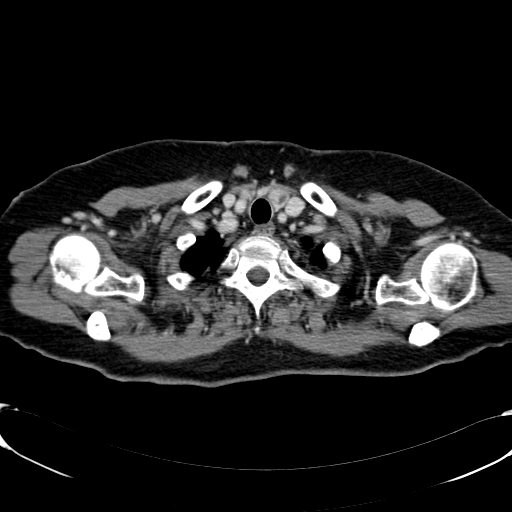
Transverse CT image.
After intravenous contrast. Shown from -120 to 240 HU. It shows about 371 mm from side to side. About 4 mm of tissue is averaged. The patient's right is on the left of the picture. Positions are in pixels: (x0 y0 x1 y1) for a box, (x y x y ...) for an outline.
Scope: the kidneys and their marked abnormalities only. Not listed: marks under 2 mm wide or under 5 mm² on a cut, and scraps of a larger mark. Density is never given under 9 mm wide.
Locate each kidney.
The slice lies above the level of the kidneys, by roughly 23 cm; no kidney tissue is cut.
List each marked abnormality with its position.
None.